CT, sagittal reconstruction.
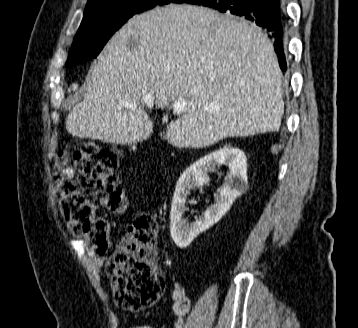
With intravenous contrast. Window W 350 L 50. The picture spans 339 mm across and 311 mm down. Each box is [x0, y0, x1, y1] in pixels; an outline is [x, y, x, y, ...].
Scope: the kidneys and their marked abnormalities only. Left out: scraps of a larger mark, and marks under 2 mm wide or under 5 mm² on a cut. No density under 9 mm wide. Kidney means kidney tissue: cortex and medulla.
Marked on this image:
Right kidney tissue: outline [224, 146, 236, 146, 244, 152, 247, 158, 246, 167, 249, 183, 239, 174, 236, 174, 229, 177, 228, 175, 230, 170, 227, 165, 221, 165, 210, 171, 207, 180, 202, 187, 197, 187, 191, 190, 187, 196, 182, 214, 183, 217, 187, 219, 191, 224, 195, 219, 200, 218, 204, 214, 205, 209, 213, 200, 214, 196, 222, 189, 225, 183, 228, 184, 227, 186, 230, 187, 231, 190, 237, 190, 237, 192, 241, 194, 229, 208, 223, 218, 211, 228, 209, 228, 207, 231, 200, 234, 191, 243, 189, 247, 186, 247, 184, 249, 177, 247, 174, 244, 170, 233, 170, 214, 177, 181, 181, 174, 192, 163, 214, 150, 222, 149].
The right kidney has a focal abnormality of 2.3 x 1.7 cm, posterior part, at [225, 173, 250, 194]; about 15 HU inside, hypodense to the adjacent parenchyma (125 HU).